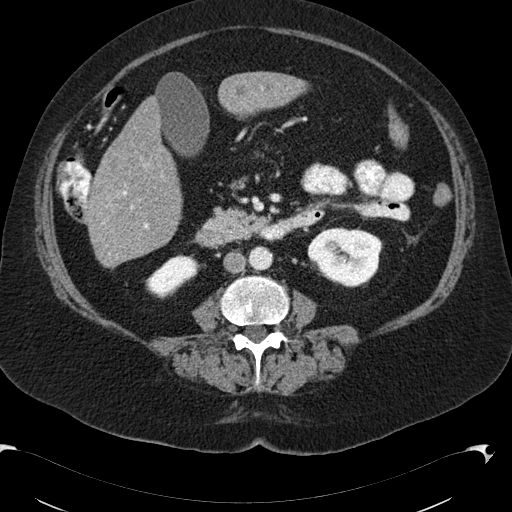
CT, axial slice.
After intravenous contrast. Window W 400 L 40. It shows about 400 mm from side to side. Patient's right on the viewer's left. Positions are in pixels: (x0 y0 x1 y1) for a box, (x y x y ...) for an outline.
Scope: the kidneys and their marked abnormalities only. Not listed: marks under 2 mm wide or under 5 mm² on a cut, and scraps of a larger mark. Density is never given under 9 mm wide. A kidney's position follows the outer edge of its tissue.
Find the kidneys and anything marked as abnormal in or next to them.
The right renal parenchyma is at (146 254 199 298); the slice crosses its lower pole. The left renal parenchyma is at (306 227 384 287); the slice crosses its lower pole.
No focal abnormality is marked in either kidney on this image.